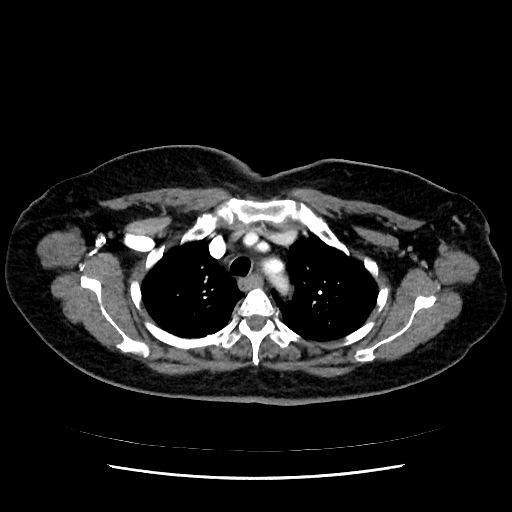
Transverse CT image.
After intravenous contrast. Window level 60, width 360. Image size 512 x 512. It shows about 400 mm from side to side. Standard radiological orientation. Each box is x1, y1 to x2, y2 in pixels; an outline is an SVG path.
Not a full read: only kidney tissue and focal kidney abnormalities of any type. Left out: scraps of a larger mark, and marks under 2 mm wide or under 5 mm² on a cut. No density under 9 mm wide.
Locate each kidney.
The slice lies above the level of the kidneys, by about 18 cm; no kidney tissue is cut.
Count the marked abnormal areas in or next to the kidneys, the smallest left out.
None.